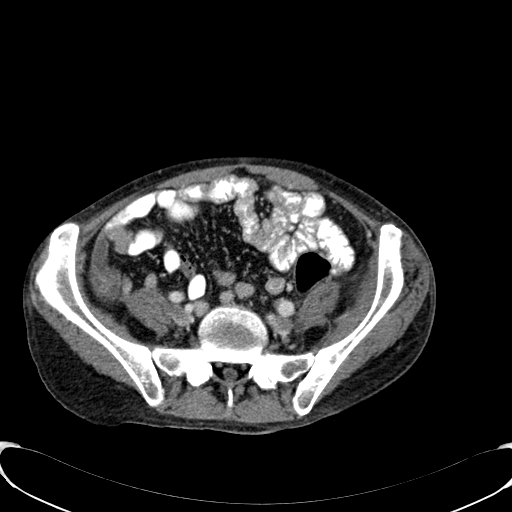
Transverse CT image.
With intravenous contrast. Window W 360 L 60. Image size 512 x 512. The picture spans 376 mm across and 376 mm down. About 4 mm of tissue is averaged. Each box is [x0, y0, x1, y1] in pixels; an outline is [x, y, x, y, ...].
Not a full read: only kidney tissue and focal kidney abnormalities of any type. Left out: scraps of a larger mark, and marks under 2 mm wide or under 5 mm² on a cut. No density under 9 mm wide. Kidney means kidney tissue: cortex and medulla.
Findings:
The slice lies below the level of the kidneys, by roughly 7 cm; no kidney tissue is cut.